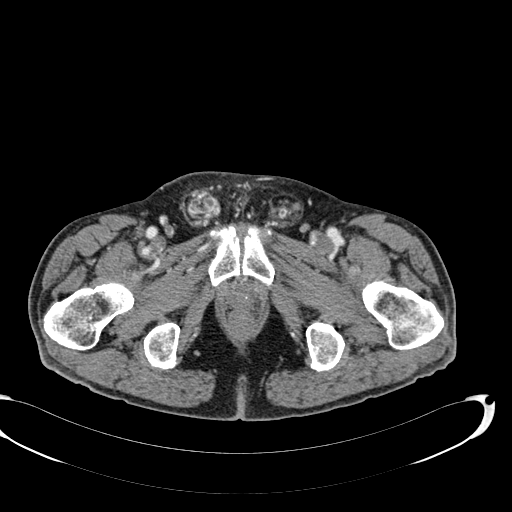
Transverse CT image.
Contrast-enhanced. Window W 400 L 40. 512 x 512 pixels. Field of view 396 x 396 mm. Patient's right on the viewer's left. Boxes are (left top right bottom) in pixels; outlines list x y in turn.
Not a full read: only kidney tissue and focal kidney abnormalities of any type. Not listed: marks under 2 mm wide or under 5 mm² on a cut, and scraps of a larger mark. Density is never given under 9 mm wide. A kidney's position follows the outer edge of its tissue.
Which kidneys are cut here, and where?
The slice lies below the level of the kidney, by about 20 cm; no kidney tissue is cut.
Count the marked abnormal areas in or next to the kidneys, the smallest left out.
None.